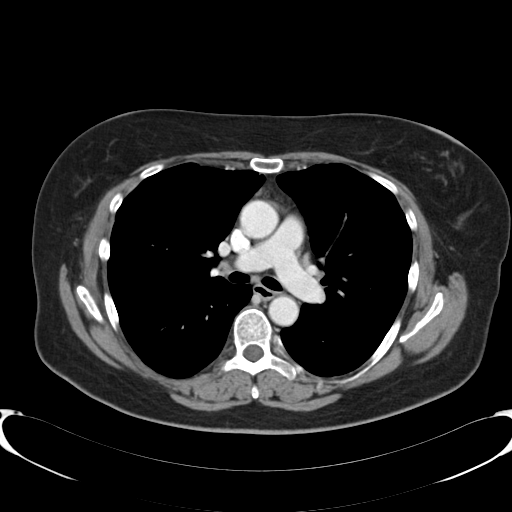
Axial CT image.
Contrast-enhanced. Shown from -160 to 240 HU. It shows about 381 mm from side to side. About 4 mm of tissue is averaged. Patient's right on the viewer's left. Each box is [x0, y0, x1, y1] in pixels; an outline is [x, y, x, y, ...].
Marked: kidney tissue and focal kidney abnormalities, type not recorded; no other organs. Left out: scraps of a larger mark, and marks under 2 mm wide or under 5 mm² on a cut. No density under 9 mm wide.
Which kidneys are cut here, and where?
No kidney is on this slice, which lies about 16 cm above the level of the kidneys.
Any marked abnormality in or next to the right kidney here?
No.
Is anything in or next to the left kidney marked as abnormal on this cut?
No.